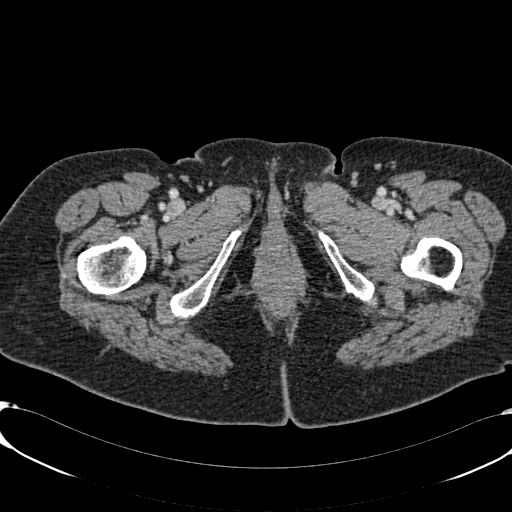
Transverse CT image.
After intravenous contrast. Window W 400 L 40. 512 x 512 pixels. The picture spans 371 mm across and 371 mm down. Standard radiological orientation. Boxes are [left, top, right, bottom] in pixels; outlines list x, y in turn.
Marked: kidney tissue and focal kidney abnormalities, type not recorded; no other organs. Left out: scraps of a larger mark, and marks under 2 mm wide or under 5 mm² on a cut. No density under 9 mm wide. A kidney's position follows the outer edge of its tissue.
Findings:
The slice lies below the level of the kidneys, by about 22 cm; no kidney tissue is cut.